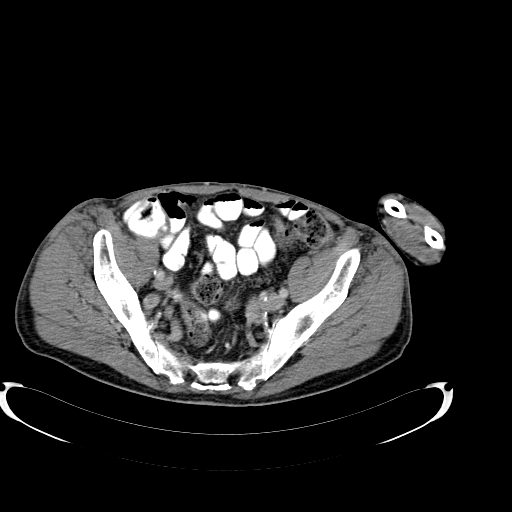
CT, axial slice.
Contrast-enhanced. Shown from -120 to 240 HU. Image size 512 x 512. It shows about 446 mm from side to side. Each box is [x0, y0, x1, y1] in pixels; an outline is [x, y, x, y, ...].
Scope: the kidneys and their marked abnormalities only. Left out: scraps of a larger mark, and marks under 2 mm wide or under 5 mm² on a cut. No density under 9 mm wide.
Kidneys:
No kidney is on this slice, which lies roughly 10 cm below the level of the kidneys.